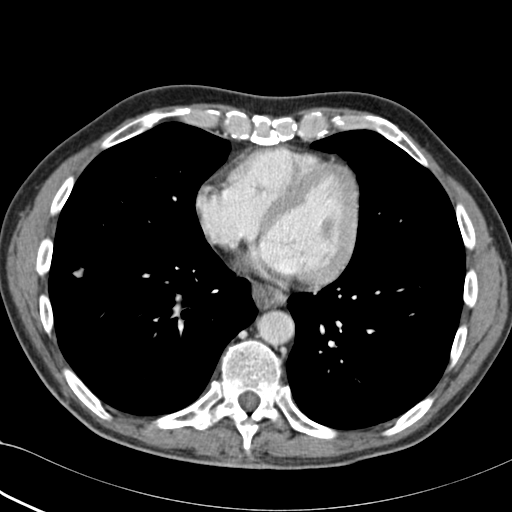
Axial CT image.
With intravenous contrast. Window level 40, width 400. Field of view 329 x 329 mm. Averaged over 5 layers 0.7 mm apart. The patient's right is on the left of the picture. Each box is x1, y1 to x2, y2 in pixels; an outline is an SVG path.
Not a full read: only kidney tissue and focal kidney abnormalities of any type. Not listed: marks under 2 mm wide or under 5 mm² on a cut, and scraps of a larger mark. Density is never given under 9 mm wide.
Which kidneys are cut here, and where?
No kidney is on this slice, which lies roughly 9 cm above the level of the kidney.
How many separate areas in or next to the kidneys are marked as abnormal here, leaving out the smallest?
None.